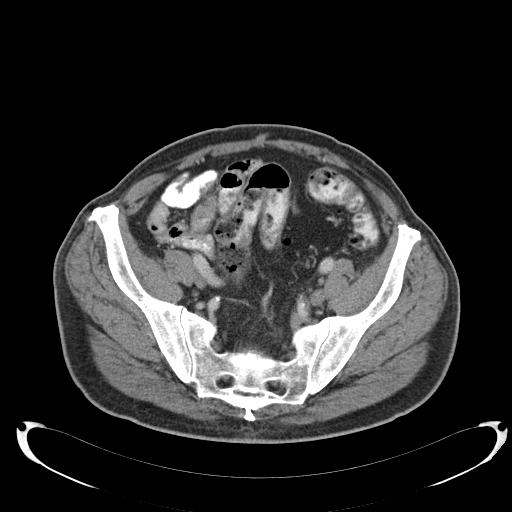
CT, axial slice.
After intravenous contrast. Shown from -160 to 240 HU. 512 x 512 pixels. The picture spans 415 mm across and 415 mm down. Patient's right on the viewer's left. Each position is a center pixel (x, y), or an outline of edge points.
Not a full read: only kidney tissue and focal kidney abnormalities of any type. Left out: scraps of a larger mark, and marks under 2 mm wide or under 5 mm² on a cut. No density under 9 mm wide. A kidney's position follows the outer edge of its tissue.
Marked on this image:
No kidney is on this slice, which lies about 8 cm below the level of the kidneys.